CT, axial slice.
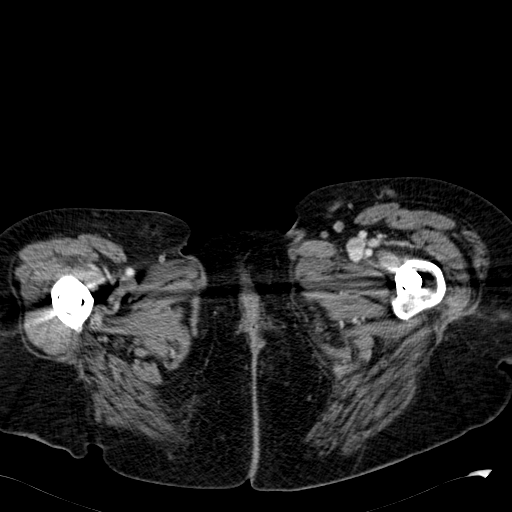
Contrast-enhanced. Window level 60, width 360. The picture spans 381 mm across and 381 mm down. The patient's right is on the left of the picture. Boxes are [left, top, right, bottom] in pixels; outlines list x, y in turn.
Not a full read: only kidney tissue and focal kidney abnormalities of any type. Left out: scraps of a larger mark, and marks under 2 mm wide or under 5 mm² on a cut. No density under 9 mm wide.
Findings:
The slice lies below the level of the kidneys, by roughly 21 cm; no kidney tissue is cut.